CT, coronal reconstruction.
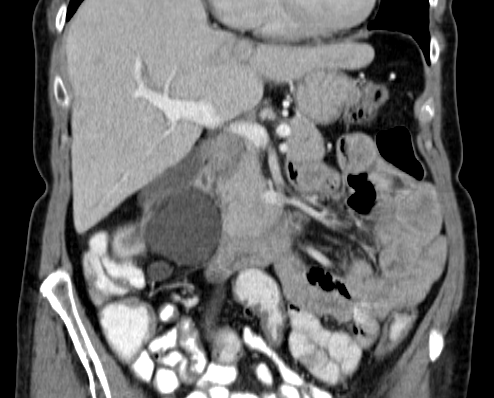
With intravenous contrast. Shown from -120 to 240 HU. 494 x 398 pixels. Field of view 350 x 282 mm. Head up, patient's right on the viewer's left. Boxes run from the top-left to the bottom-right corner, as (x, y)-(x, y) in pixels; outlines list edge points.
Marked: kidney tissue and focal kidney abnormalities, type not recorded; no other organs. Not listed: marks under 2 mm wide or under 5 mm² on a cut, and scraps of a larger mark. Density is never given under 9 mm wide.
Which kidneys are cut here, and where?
Right kidney tissue: (111, 223)-(146, 258). No left kidney on this image.
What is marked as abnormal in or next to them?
No focal abnormality is marked in the right kidney on this image.